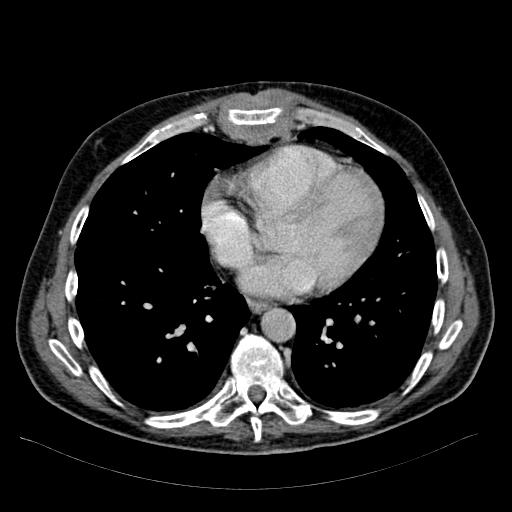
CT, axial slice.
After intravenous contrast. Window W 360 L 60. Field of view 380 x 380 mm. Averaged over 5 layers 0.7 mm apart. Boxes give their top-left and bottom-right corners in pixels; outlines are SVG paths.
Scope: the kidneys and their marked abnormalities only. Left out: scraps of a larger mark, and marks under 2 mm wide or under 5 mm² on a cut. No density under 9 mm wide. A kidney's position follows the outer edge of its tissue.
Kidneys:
This slice is about 10 cm above the level of the kidneys and shows no kidney.